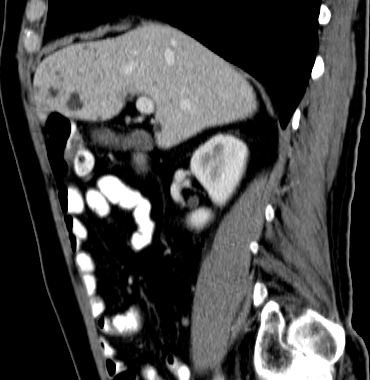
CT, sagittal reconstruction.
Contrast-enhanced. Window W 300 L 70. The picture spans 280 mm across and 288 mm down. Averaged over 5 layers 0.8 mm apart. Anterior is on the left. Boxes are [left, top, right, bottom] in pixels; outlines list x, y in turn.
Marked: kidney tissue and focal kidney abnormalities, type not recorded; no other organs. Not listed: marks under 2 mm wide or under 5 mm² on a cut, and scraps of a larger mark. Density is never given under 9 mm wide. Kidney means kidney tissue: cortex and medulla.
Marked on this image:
Right kidney tissue: in two parts, outline [199, 208, 205, 208, 209, 210, 210, 211, 210, 218, 209, 221, 204, 226, 201, 228, 196, 228, 190, 223, 190, 216, 195, 210, 197, 210] and outline [218, 133, 233, 134, 243, 143, 247, 149, 243, 174, 232, 194, 223, 204, 217, 204, 213, 202, 208, 192, 194, 176, 191, 170, 191, 160, 194, 153, 202, 145].